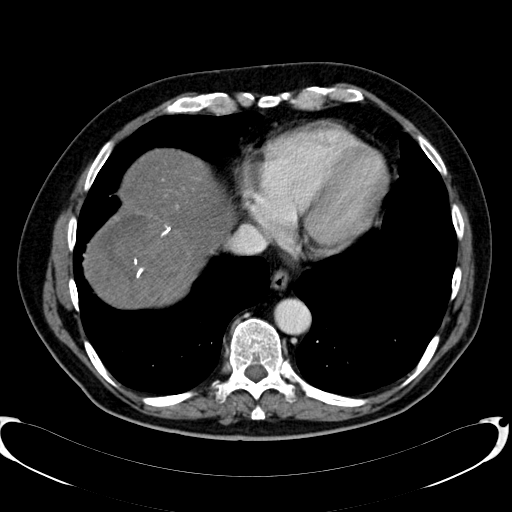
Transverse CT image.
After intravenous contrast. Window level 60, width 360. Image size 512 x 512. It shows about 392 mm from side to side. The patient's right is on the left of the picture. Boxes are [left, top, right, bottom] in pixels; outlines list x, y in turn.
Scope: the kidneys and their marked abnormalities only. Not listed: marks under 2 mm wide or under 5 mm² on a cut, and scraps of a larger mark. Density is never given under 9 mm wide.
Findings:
This slice is roughly 6 cm above the level of the kidneys and shows no kidney.